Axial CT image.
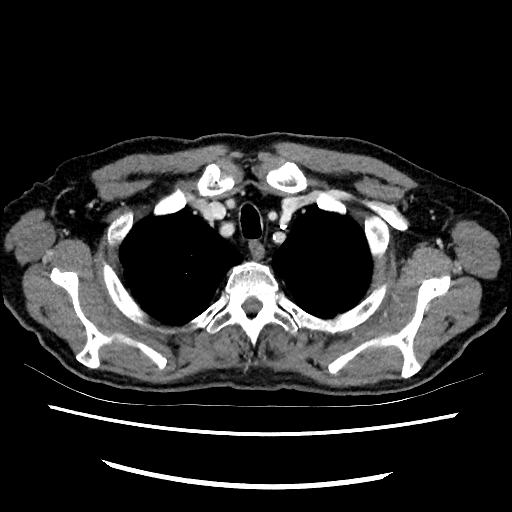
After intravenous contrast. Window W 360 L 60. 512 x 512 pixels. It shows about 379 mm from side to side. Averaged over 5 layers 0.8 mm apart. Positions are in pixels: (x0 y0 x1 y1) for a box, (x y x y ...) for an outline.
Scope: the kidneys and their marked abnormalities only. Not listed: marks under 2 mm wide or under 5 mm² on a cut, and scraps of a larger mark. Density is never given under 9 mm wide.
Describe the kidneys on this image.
No kidney is on this slice, which lies about 25 cm above the level of the kidneys.